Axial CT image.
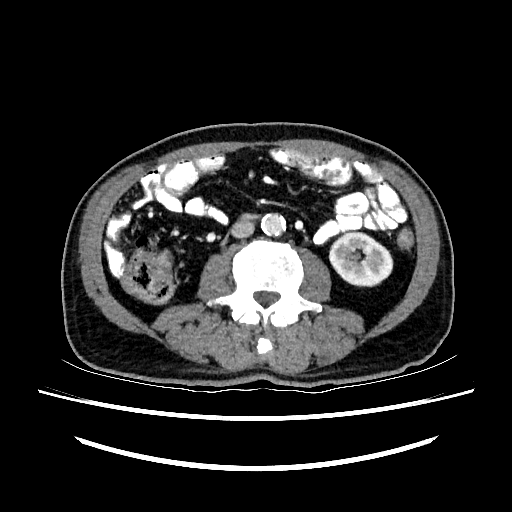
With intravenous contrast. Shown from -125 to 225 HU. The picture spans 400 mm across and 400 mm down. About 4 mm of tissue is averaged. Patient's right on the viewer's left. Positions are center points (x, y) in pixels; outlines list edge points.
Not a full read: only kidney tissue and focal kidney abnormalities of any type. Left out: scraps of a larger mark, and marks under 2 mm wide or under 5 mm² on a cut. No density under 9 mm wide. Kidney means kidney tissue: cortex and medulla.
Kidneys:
No right kidney on this image. Left kidney tissue: outline (349, 233) (365, 233) (379, 241) (390, 251) (391, 257) (393, 259) (394, 269) (392, 273) (380, 285) (375, 287) (360, 287) (354, 284) (347, 283) (332, 268) (329, 262) (329, 250) (331, 248) (333, 241) (342, 235), at the level of its lower pole.
The left kidney shows no marked abnormality here.